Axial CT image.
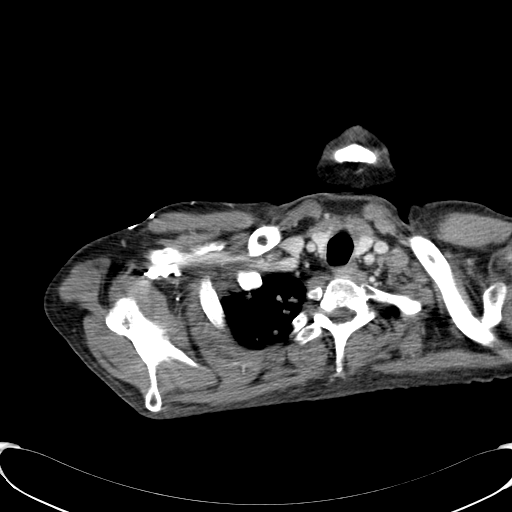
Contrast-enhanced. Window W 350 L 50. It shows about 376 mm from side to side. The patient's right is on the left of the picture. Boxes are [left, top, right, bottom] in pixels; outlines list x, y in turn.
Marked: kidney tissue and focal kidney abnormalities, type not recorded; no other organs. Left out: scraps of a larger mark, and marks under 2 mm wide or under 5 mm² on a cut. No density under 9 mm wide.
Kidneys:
The slice lies above the level of the kidneys, by about 25 cm; no kidney tissue is cut.